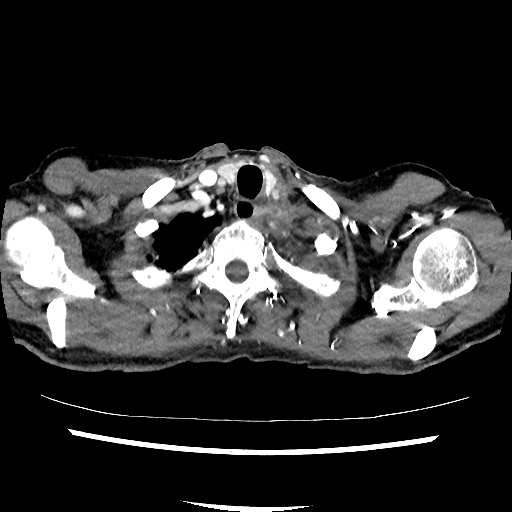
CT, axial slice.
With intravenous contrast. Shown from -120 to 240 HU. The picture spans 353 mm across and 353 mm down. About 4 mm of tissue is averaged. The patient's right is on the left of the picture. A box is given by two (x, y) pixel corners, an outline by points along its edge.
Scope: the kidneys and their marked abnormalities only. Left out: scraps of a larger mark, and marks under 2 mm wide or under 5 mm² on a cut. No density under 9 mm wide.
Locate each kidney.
No kidney is on this slice, which lies roughly 23 cm above the level of the kidneys.
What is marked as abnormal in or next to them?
None.